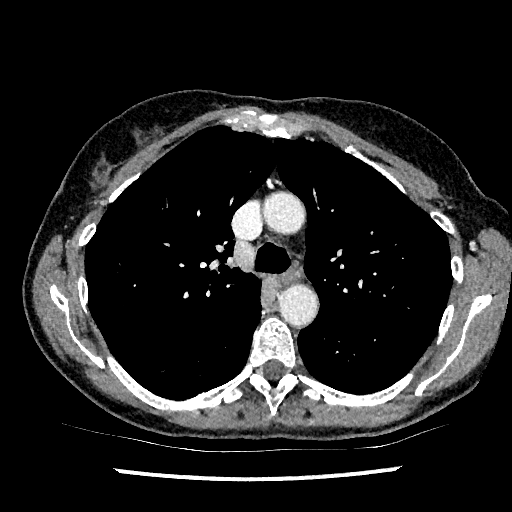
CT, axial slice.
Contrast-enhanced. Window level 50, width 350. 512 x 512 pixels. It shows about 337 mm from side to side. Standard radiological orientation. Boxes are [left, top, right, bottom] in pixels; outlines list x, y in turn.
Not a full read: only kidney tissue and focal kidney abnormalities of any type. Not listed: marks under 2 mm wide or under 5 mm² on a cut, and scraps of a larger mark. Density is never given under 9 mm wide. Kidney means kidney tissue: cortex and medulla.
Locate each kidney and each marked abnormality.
The slice lies above the level of the kidneys, by roughly 18 cm; no kidney tissue is cut.